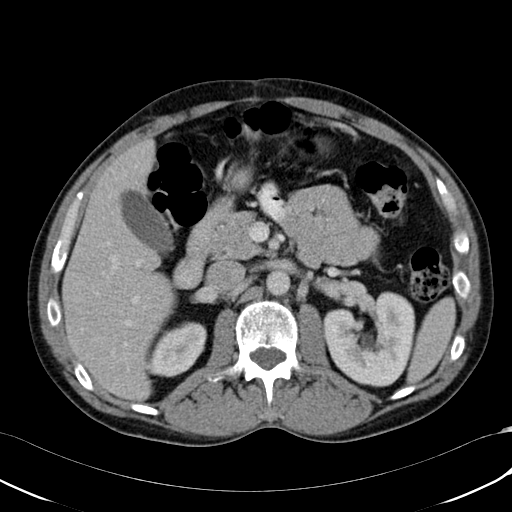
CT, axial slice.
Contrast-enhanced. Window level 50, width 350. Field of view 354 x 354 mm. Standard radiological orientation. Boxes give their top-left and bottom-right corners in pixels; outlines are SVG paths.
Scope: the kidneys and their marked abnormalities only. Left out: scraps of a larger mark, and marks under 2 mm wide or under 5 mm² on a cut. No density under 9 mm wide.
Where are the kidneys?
Right kidney tissue: outline M192 323L200 325L206 331L205 344L193 365L186 371L173 376L154 373L150 368V362L152 355L161 338L172 330L181 329L187 324Z, cut through its upper pole. Left kidney tissue: outline M384 293H395L401 295L406 298L411 304L414 313V340L410 351L408 363L403 373L396 381L386 386L363 385L355 381L336 366L326 342L323 322L329 312L337 309L348 310L355 321L356 345L359 346L363 351L375 350L379 346L378 335L380 330L377 326L380 317V313L377 303L380 295Z.
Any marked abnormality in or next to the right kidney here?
No. The right kidney shows no marked focal lesion here.
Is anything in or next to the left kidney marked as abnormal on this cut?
No. The left kidney shows no marked focal lesion here.